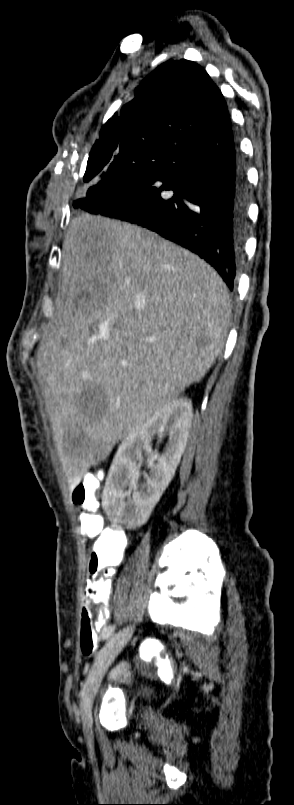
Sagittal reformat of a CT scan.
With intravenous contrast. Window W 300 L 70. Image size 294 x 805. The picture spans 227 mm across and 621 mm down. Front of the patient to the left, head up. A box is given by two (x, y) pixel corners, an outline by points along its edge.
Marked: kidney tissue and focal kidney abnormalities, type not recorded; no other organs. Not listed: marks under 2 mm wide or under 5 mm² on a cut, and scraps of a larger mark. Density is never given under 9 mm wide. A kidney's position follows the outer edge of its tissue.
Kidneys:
Right kidney tissue: outline (175, 399) (186, 399) (192, 405) (193, 418) (188, 429) (184, 453) (180, 456) (179, 463) (173, 478) (152, 510) (146, 523) (134, 529) (128, 529) (123, 525) (113, 525) (103, 507) (103, 496) (106, 478) (114, 462) (114, 457) (117, 454) (120, 445) (130, 432) (143, 426).